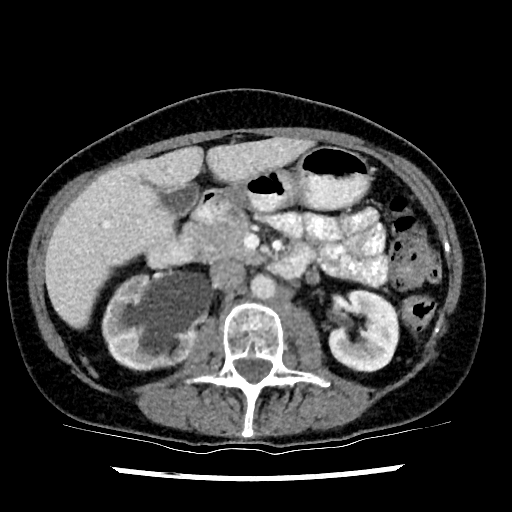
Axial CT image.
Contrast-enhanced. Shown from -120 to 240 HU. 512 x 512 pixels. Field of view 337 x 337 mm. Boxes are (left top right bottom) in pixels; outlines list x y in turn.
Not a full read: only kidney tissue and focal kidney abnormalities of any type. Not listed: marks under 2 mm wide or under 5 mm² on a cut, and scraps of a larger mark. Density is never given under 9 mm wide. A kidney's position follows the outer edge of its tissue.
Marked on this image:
The right renal parenchyma is at (101 273 198 373), cut through its interpolar region. Left kidney tissue: (328 288 402 374); the slice crosses its interpolar region.
No abnormality is recorded in either kidney on this cut.